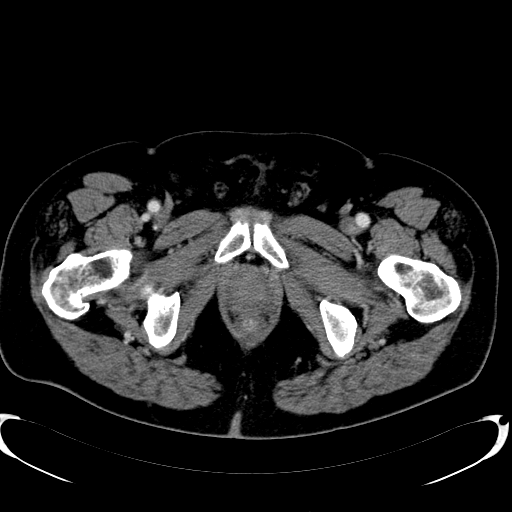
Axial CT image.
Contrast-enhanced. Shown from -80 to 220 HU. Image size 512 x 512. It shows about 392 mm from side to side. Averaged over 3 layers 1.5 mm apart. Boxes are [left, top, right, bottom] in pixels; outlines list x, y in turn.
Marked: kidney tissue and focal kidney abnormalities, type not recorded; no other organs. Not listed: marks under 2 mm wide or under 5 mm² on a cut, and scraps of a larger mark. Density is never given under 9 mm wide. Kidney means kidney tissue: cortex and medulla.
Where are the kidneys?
No kidney is on this slice, which lies about 18 cm below the level of the kidneys.
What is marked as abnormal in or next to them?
None.